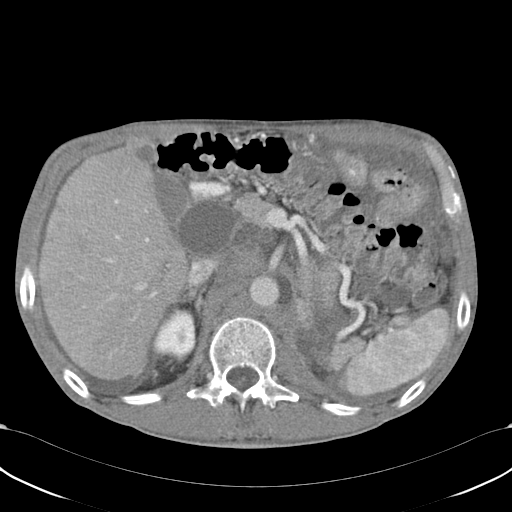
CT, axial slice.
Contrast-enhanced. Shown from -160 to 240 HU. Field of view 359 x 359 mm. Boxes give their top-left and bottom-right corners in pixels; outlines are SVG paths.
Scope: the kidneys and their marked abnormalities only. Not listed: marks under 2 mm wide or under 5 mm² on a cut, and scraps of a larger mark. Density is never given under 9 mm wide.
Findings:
Right kidney tissue: outline M181 312H185L186 314L190 315L193 319L195 335L193 349L184 357H177L176 355L170 354L169 352L168 354H164L163 352L158 351L155 348V339L157 338L158 332L160 331L161 327L165 322L169 321L174 315L180 314Z, at the level of its upper third. No left kidney on this image.
No focal abnormality is marked in the right kidney on this image.